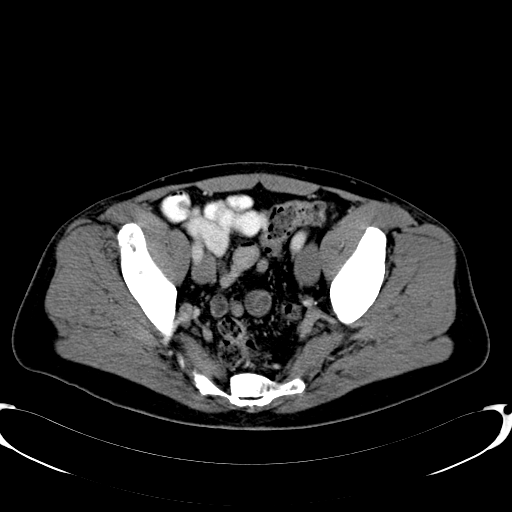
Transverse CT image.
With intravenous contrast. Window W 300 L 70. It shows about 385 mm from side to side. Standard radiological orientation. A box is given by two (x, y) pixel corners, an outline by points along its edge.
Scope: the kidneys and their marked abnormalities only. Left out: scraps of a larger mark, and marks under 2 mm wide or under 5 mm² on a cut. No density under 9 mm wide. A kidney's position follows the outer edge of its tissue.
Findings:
The slice lies below the level of the kidneys, by roughly 11 cm; no kidney tissue is cut.